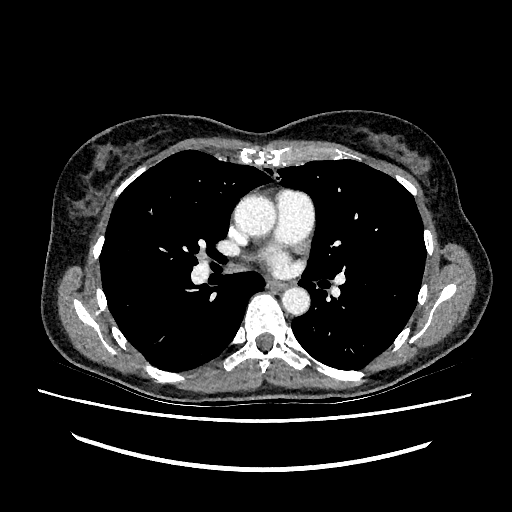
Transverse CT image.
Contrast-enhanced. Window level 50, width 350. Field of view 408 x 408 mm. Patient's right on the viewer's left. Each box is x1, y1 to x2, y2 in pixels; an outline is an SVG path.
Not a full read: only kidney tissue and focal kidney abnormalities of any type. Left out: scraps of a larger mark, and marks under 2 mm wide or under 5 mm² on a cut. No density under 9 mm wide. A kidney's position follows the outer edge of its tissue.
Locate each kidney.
No kidney is on this slice, which lies roughly 13 cm above the level of the kidneys.
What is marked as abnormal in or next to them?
None.